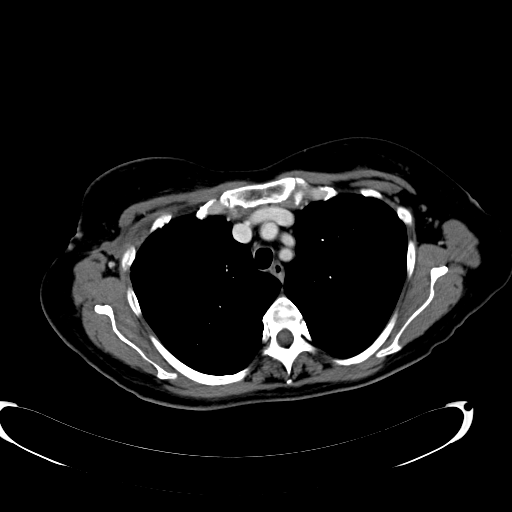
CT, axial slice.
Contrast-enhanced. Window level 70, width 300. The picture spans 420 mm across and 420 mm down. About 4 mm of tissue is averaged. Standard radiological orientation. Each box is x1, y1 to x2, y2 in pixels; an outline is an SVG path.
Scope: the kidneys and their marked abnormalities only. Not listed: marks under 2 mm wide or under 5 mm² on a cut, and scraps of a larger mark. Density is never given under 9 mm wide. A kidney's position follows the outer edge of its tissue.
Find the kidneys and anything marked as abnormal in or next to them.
No kidney is on this slice, which lies about 20 cm above the level of the kidneys.